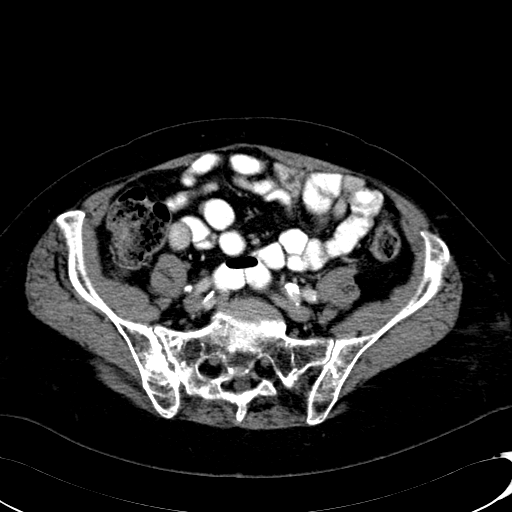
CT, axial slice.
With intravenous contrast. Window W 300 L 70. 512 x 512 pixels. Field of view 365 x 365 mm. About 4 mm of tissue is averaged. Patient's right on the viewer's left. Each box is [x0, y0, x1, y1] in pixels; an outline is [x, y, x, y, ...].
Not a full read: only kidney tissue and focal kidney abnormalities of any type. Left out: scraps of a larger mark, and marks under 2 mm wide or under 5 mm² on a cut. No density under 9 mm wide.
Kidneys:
The slice lies below the level of the kidneys, by about 5 cm; no kidney tissue is cut.